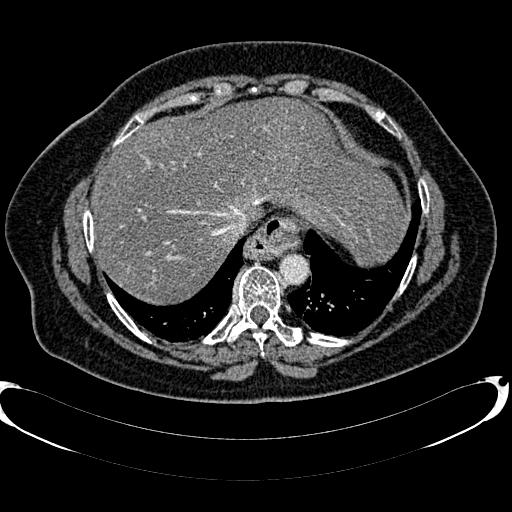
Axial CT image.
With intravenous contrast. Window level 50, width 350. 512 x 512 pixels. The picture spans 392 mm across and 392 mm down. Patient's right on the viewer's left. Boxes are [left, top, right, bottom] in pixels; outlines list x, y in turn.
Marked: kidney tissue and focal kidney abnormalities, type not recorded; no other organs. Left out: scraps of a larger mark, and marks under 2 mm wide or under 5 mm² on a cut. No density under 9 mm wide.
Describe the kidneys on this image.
No kidney is on this slice, which lies about 6 cm above the level of the kidneys.